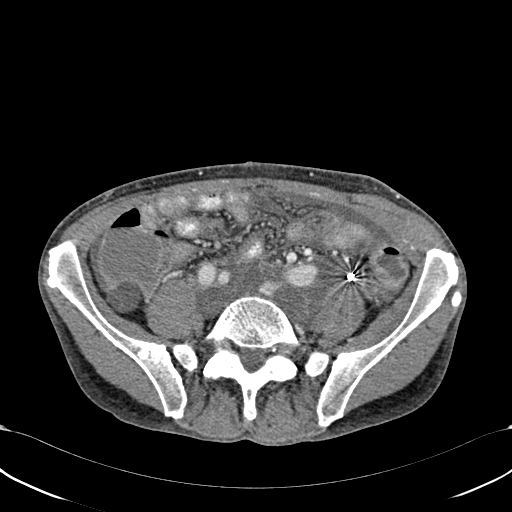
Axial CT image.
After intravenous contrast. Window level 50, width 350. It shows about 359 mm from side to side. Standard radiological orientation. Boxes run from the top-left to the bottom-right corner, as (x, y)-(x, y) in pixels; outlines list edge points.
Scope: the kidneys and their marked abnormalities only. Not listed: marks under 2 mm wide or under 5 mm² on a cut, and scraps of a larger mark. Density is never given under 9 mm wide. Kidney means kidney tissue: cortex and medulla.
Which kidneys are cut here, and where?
No kidney is on this slice, which lies about 3 cm below the level of the kidney.
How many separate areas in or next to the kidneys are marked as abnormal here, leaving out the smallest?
None.